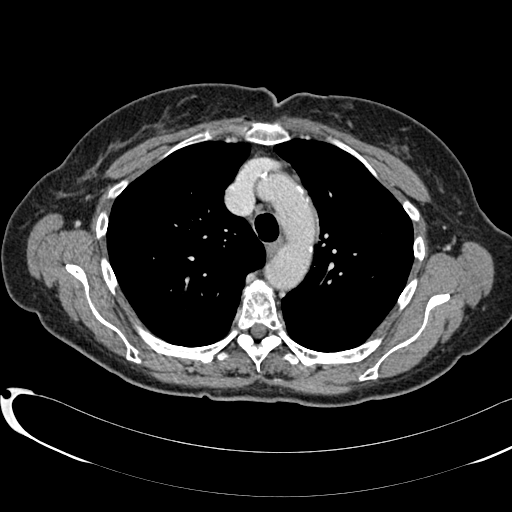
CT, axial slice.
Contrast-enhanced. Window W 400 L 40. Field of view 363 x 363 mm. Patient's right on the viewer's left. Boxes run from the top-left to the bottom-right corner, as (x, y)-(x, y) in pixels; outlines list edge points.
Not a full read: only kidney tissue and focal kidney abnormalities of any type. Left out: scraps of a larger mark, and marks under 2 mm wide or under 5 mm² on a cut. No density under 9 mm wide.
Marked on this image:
No kidney is on this slice, which lies about 19 cm above the level of the kidneys.